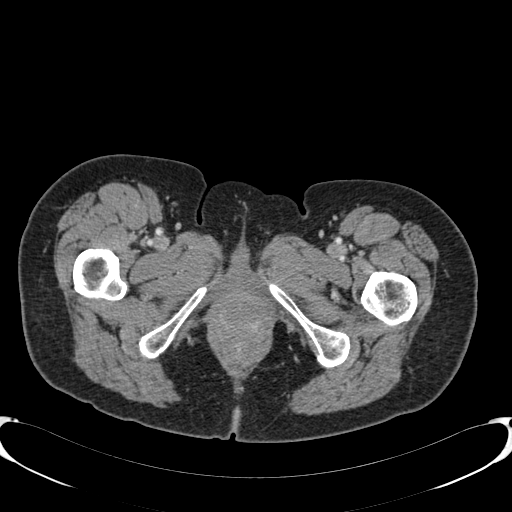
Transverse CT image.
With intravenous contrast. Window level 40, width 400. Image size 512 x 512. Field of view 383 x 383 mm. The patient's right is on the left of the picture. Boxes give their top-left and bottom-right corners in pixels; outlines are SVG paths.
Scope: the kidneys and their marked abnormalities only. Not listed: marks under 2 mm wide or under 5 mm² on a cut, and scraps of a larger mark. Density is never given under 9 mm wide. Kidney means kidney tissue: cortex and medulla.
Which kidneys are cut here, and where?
The slice lies below the level of the kidneys, by roughly 21 cm; no kidney tissue is cut.
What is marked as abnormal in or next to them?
None.